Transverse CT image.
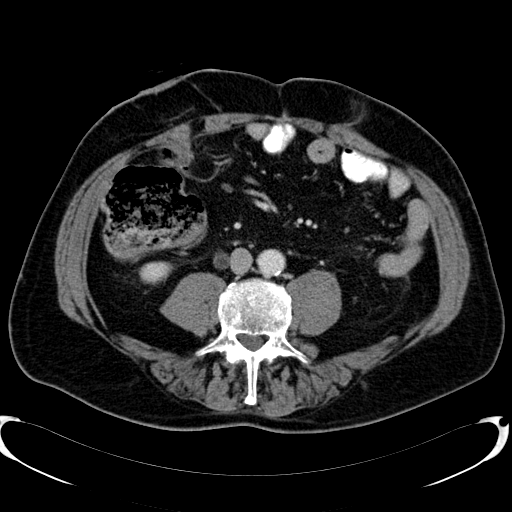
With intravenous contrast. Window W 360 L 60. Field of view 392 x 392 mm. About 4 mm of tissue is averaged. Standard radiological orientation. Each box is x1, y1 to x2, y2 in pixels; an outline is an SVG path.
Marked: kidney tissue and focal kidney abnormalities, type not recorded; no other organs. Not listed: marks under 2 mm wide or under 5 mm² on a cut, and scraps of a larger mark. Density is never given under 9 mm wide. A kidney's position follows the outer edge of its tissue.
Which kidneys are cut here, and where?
Right kidney tissue: outline M158 261H163L164 263L170 264L171 266L170 273L162 281L153 283L152 282H146L141 276L142 268L146 264L157 263Z, cut through its lower pole. No left kidney on this image.
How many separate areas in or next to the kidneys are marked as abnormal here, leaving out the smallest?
None.
The right kidney shows no marked abnormality here.